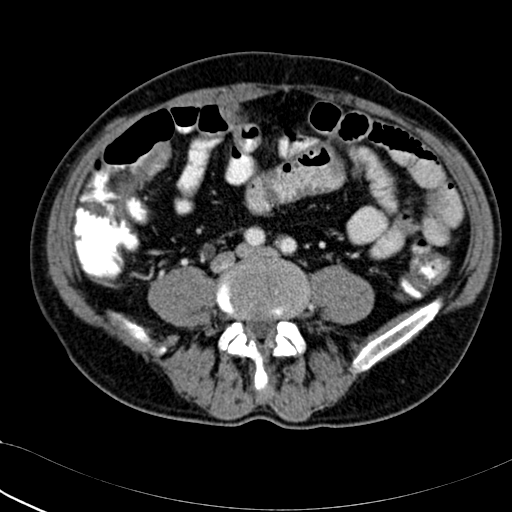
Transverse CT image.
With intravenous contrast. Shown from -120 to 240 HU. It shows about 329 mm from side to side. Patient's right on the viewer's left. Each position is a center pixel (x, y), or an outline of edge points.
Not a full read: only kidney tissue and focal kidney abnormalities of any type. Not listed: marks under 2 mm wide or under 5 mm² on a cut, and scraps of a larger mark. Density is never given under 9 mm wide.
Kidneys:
This slice is roughly 3 cm below the level of the kidney and shows no kidney.